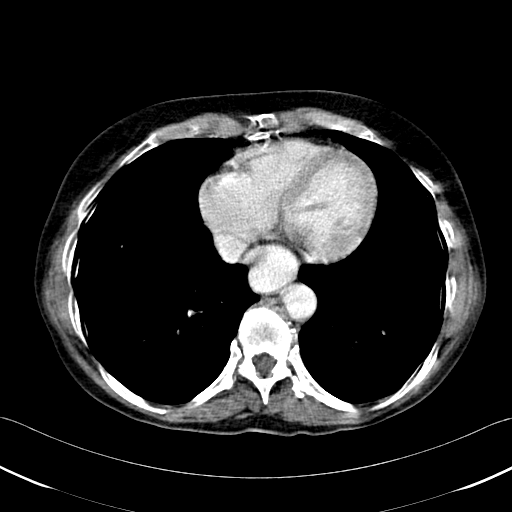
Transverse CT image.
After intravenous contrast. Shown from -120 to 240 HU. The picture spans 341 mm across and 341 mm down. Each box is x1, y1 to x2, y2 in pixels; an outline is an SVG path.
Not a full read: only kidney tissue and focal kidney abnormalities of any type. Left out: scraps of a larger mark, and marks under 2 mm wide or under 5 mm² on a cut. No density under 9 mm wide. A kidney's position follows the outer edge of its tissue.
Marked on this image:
This slice is roughly 5 cm above the level of the kidneys and shows no kidney.